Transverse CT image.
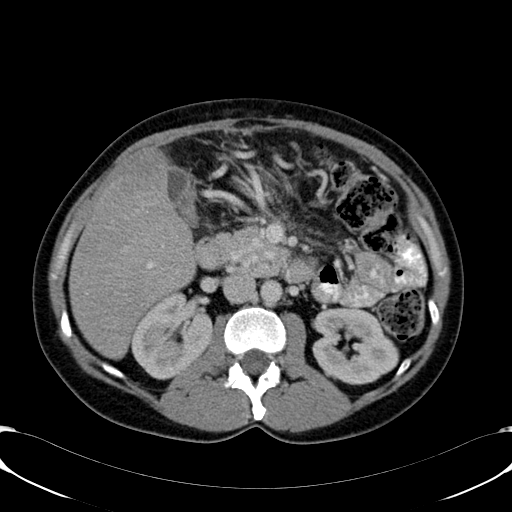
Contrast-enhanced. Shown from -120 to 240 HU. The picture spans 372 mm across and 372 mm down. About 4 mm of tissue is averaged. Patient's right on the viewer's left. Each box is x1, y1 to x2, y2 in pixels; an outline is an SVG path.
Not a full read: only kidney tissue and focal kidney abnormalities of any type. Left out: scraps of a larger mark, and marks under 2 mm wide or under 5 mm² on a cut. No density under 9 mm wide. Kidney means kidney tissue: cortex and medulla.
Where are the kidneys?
Right kidney tissue: x1=130 y1=291 x2=214 y2=382, at the level of its mid portion. Left kidney x1=311 y1=306 x2=401 y2=386.
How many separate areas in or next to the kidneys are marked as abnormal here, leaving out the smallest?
None.
No focal abnormality is marked in either kidney on this image.